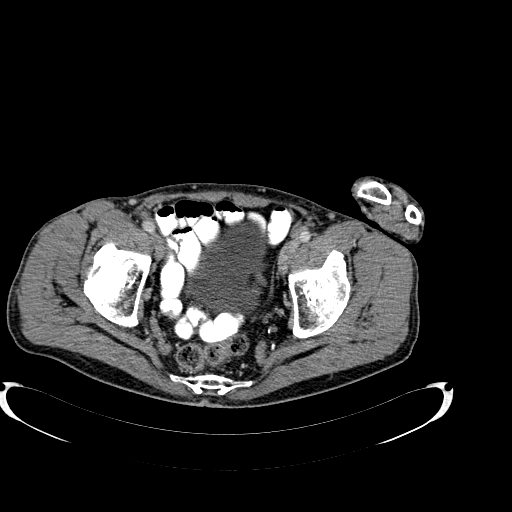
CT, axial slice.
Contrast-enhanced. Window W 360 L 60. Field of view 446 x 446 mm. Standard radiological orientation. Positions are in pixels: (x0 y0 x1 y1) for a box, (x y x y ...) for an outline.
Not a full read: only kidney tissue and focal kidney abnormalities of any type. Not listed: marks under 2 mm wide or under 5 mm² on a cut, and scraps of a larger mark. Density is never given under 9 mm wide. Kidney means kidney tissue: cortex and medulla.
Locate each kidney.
This slice is roughly 13 cm below the level of the kidneys and shows no kidney.
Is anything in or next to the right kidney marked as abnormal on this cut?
No.
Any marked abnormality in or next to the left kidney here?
No.